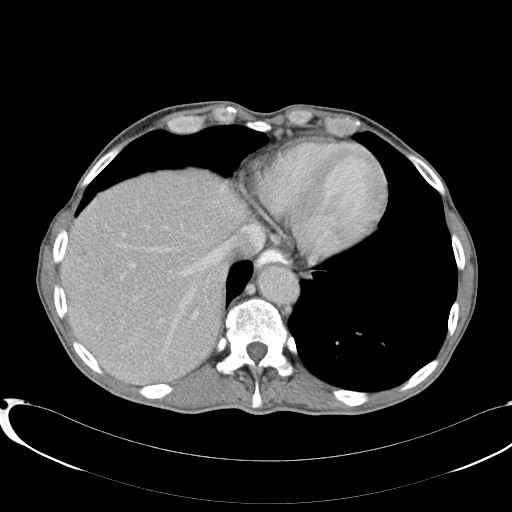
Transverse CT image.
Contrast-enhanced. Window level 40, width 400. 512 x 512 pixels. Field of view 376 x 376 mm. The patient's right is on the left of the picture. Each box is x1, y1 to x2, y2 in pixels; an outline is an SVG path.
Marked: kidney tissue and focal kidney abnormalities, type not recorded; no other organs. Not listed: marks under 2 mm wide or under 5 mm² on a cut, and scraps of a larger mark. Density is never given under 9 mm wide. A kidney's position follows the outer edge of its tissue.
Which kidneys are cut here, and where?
The slice lies above the level of the kidneys, by about 3 cm; no kidney tissue is cut.
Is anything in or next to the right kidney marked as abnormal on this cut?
No.
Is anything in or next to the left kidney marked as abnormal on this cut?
No.